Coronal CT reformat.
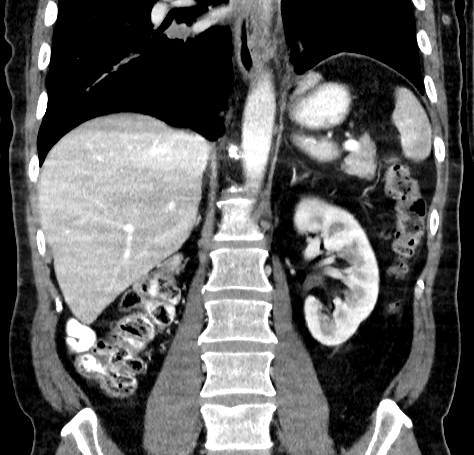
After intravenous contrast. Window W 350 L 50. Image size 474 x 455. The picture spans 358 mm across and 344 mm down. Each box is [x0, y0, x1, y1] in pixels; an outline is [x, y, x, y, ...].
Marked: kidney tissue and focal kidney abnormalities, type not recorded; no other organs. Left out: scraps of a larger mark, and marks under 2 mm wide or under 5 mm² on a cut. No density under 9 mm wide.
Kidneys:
The right kidney is absent. Left kidney [293, 197, 380, 348].
No focal abnormality is recorded in the left kidney on this cut.